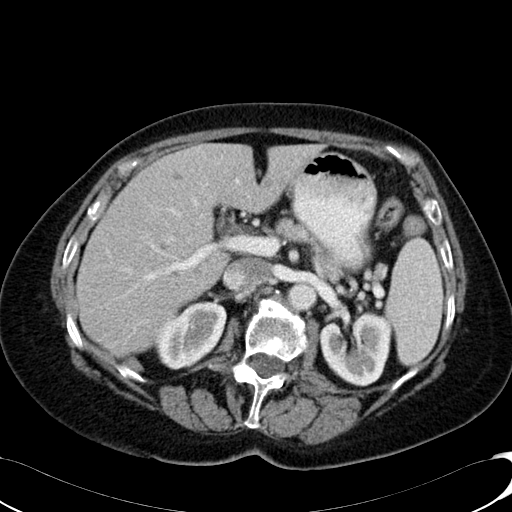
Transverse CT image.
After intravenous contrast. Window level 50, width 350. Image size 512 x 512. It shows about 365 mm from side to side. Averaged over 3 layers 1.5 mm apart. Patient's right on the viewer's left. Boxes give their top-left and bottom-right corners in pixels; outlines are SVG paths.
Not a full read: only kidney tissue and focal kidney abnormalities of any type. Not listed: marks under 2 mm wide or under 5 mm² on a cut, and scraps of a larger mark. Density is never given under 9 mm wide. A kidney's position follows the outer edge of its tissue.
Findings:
Right kidney tissue: outline M204 303L219 304L226 311V324L224 326L219 341L216 343L213 349H211L205 356H203L198 362H196L192 366L178 369H173L170 366H167L165 363L161 361L159 353V335L161 328L171 318L179 316L188 307L193 306L194 304Z, cut through its upper pole. Left kidney tissue: outline M363 314H373L374 316L383 318L386 321L390 328V344L389 353L387 354L383 372L379 379L376 382L369 384L368 386H356L355 384L346 382L341 377H339L325 361L323 350L321 349V331L323 330L325 325L337 324L339 329L341 330V340L345 342L346 350L350 352L355 347L356 344V340L353 337V323L355 322L356 318L362 316Z.
The left kidney shows no marked abnormality here.